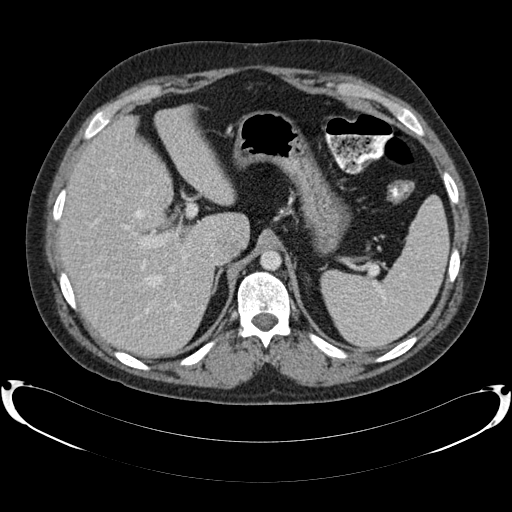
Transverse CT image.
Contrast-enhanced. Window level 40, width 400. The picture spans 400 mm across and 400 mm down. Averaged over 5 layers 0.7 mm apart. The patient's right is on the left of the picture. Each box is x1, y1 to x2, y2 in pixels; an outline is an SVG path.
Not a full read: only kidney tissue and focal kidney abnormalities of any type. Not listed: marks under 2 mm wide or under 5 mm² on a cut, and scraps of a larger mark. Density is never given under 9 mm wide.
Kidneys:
The slice lies above the level of the kidneys, by about 3 cm; no kidney tissue is cut.